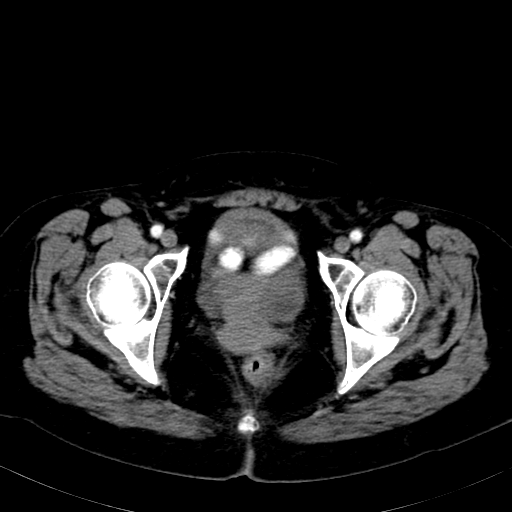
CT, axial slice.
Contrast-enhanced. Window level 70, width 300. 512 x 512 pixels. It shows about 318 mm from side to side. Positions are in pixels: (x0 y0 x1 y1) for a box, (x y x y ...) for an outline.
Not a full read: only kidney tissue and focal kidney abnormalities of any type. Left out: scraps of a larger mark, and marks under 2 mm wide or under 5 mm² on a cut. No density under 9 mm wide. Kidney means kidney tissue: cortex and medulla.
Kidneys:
This slice is roughly 19 cm below the level of the kidneys and shows no kidney.